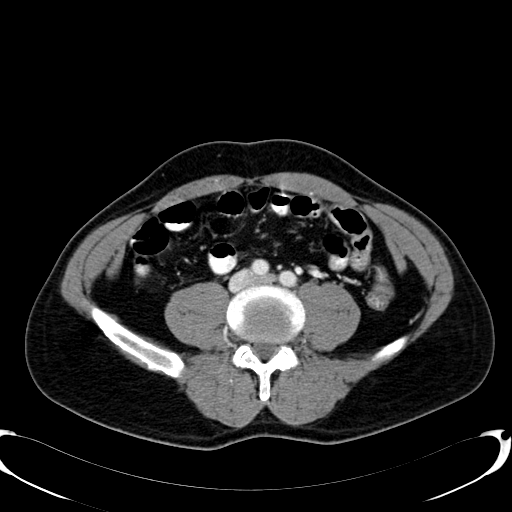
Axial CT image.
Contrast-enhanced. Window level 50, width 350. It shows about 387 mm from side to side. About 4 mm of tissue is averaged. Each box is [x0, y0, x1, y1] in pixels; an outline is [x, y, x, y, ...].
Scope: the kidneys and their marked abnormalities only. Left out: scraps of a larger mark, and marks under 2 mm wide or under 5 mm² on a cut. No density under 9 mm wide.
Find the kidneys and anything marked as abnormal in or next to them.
No kidney is on this slice, which lies roughly 7 cm below the level of the kidney.